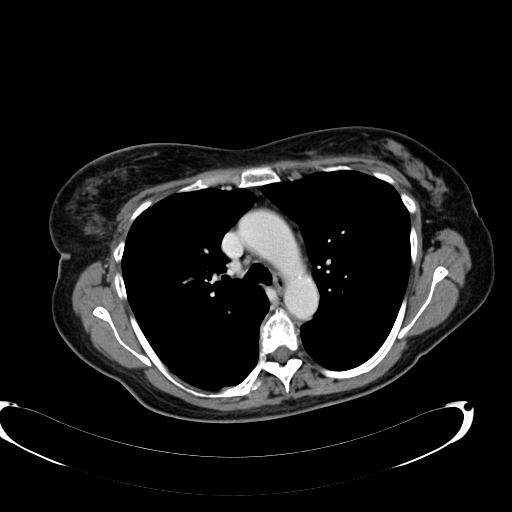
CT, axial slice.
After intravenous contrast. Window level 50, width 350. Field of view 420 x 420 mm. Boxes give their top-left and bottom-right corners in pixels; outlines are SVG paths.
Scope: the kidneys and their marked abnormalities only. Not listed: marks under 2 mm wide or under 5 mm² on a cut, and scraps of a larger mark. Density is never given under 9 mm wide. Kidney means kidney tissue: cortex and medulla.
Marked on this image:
The slice lies above the level of the kidneys, by roughly 17 cm; no kidney tissue is cut.